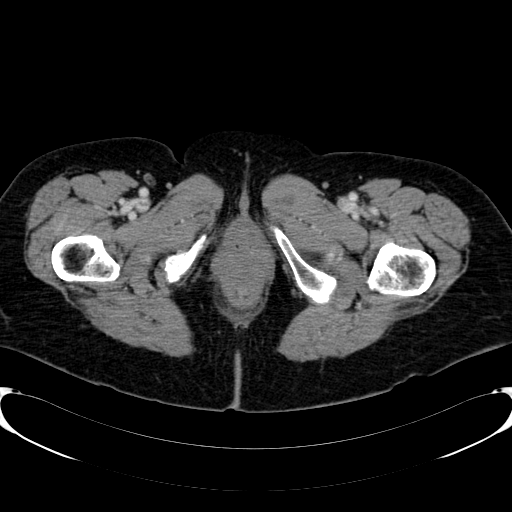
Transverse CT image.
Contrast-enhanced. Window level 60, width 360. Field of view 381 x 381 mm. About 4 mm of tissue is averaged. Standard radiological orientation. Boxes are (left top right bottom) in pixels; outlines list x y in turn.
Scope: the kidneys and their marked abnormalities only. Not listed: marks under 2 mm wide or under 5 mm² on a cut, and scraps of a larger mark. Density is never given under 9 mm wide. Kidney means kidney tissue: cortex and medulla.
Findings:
No kidney is on this slice, which lies roughly 19 cm below the level of the kidneys.